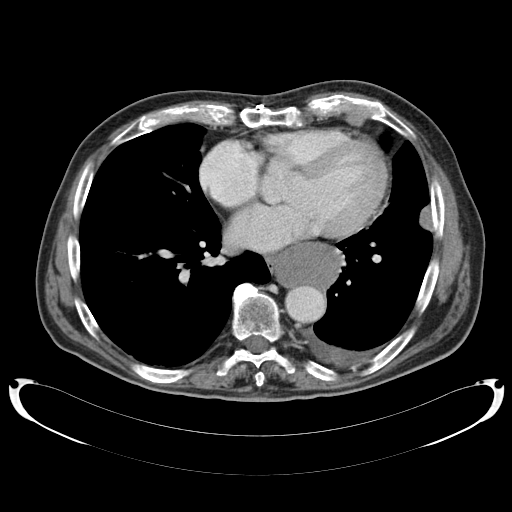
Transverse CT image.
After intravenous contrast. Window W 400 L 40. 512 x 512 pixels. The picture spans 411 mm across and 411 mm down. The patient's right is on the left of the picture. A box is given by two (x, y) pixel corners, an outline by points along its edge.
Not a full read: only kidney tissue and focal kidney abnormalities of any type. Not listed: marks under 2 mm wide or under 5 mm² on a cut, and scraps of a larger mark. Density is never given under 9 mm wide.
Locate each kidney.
The slice lies above the level of the kidneys, by roughly 10 cm; no kidney tissue is cut.
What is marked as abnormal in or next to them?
None.